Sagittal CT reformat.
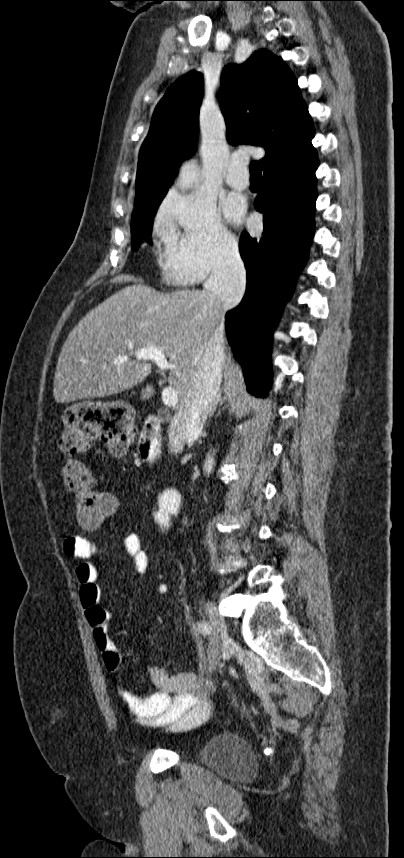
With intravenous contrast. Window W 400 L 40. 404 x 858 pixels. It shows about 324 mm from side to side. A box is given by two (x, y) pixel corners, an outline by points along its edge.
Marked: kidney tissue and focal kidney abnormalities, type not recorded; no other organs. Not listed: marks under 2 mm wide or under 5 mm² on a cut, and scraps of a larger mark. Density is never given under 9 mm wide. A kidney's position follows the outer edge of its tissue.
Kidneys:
Right kidney (156, 487)-(182, 526).
No focal abnormality is marked in the right kidney on this image.